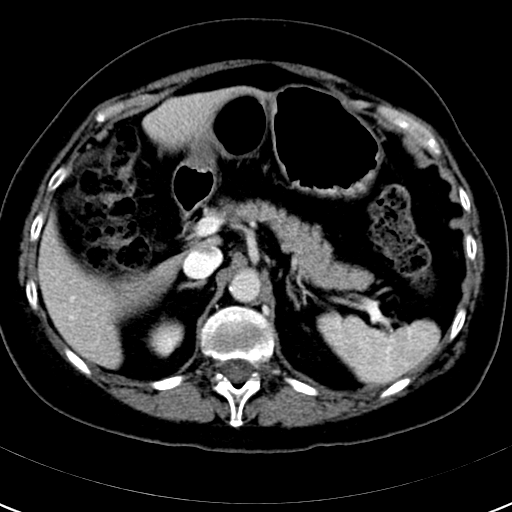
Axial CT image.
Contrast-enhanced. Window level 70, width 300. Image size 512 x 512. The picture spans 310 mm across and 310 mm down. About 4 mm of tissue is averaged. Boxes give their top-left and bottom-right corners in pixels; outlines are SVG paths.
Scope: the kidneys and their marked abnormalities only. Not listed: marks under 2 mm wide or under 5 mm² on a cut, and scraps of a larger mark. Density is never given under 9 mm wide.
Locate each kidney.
Right kidney tissue: x1=150 y1=321 x2=186 y2=358; the slice crosses its upper pole. This cut lies at the very end of the left kidney.
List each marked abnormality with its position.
No focal abnormality is recorded in the right kidney on this cut.